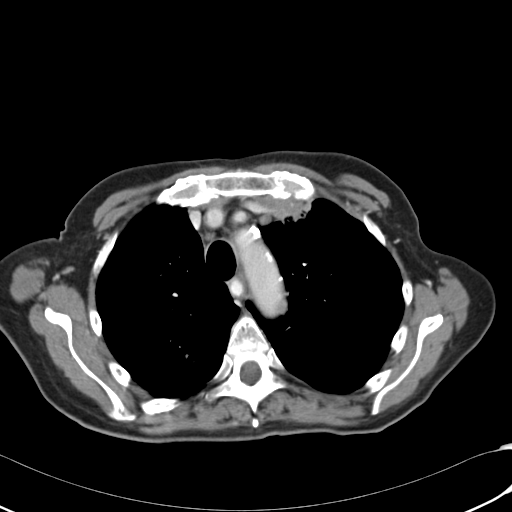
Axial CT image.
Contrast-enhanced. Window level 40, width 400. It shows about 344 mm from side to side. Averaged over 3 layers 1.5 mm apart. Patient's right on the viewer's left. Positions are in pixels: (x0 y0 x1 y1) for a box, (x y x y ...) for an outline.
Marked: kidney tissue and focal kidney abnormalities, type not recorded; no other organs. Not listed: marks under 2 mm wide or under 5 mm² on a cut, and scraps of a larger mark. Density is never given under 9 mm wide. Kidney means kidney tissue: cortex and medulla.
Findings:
The slice lies above the level of the kidneys, by about 18 cm; no kidney tissue is cut.